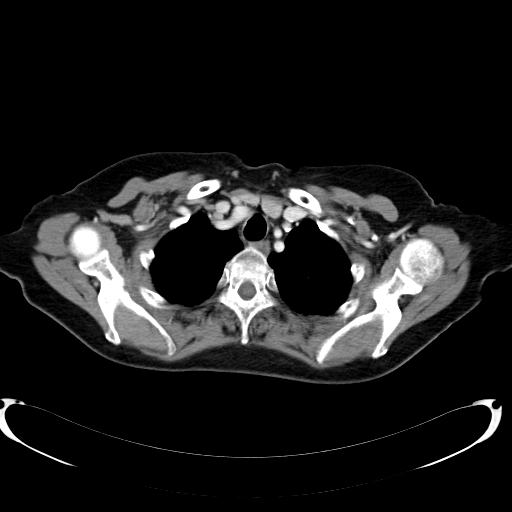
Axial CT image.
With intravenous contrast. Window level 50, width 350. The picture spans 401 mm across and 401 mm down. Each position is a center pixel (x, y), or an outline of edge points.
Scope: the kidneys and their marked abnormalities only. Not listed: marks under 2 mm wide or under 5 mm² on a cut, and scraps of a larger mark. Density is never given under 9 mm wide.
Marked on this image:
No kidney is on this slice, which lies roughly 21 cm above the level of the kidneys.